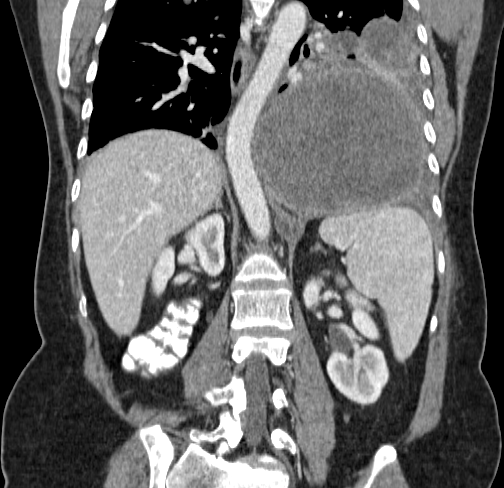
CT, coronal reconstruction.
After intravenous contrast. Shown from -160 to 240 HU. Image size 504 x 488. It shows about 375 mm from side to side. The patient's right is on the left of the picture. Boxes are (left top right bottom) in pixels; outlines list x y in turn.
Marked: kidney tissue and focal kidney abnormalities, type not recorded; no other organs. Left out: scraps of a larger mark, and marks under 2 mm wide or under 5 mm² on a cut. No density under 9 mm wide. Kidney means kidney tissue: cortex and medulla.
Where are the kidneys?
Right kidney tissue: in two parts, outline (167 248 173 248 174 250 174 274 165 285 165 290 162 294 156 294 152 290 153 276 154 275 154 265) and outline (207 216 220 216 224 222 225 266 221 274 218 274 216 276 207 274 203 267 201 266 199 254 192 243 185 242 187 238 186 234 190 231 190 228). Left kidney tissue: in three parts, outline (307 282 315 282 319 287 319 296 317 298 317 304 314 306 314 310 310 310 305 303 304 292), outline (365 347 378 347 382 351 384 351 385 363 388 373 387 383 382 388 379 394 378 401 371 405 360 405 354 401 350 401 347 397 340 393 332 383 327 371 329 356 334 351 341 351 345 353 349 359 359 359 363 355 362 349) and outline (355 312 363 312 372 319 372 321 378 329 378 338 377 339 369 339 366 335 359 331 353 325 352 318 353 314).
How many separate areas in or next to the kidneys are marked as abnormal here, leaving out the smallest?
None.
No lesion is recorded in either kidney on this cut.